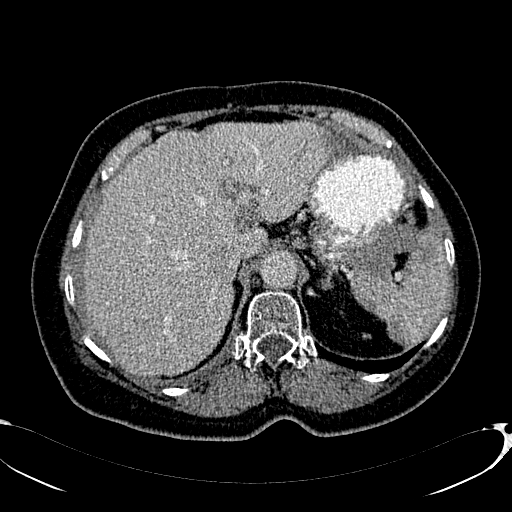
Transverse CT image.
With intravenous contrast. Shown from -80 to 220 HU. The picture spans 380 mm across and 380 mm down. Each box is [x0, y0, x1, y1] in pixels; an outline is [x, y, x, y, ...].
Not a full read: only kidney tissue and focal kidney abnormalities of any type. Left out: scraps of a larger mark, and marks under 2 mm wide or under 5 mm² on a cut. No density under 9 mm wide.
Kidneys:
The slice lies above the level of the kidneys, by less than 3 cm; no kidney tissue is cut.